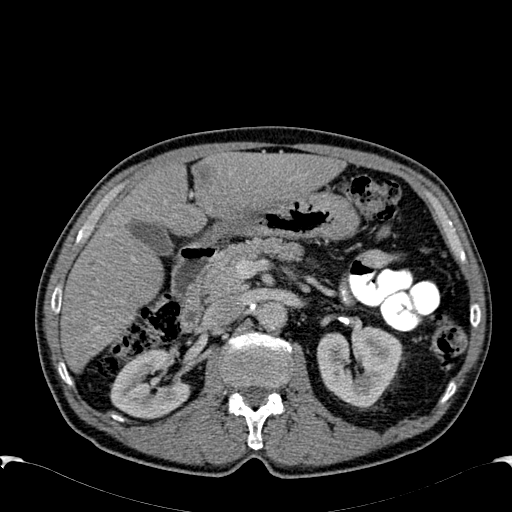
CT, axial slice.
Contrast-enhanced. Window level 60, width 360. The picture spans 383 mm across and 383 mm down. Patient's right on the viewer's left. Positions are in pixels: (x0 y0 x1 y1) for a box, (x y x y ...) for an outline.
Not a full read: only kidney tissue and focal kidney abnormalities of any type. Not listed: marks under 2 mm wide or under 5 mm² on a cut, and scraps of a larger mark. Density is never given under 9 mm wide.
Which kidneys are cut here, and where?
Right kidney tissue: (109 348 192 421); the slice crosses its middle third. Left kidney (315 325 403 409).
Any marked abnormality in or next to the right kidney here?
No. No focal abnormality is recorded in the right kidney on this cut.
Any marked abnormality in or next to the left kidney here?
No. No focal abnormality is marked in the left kidney on this image.